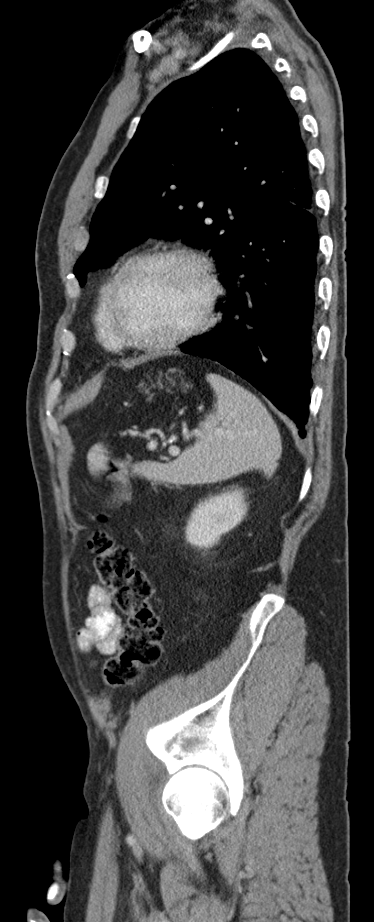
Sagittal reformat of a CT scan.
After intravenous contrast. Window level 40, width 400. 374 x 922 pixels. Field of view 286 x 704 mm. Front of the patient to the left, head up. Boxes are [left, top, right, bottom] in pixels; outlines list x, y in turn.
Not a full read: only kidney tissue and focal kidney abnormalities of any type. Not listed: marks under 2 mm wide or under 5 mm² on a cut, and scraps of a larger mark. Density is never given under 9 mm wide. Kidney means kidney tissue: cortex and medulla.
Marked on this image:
The left renal parenchyma is at [183, 489, 249, 550].
No focal lesion is recorded in the left kidney on this cut.